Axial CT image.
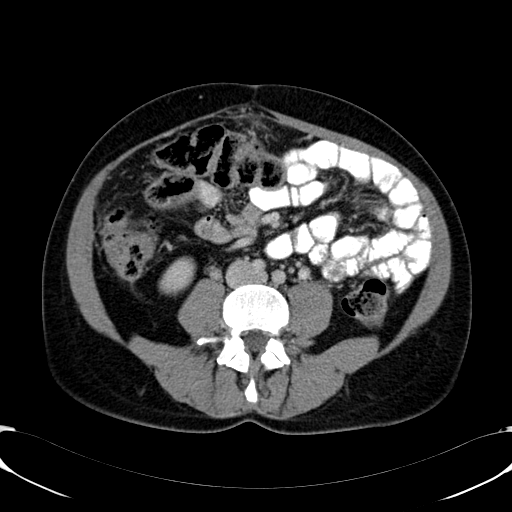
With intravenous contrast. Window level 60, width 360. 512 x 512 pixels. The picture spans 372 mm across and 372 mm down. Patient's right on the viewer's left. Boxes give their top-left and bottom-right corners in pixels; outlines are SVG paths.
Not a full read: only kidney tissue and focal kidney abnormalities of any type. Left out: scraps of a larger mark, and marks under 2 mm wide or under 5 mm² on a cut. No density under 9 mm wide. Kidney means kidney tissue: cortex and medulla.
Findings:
Right kidney tissue: outline M182 256H190L195 261L196 264L195 277L192 283L183 291L174 295H165L160 291L161 277L167 268L177 258Z; the slice crosses its lower pole. No left kidney on this image.
No focal abnormality is marked in the right kidney on this image.